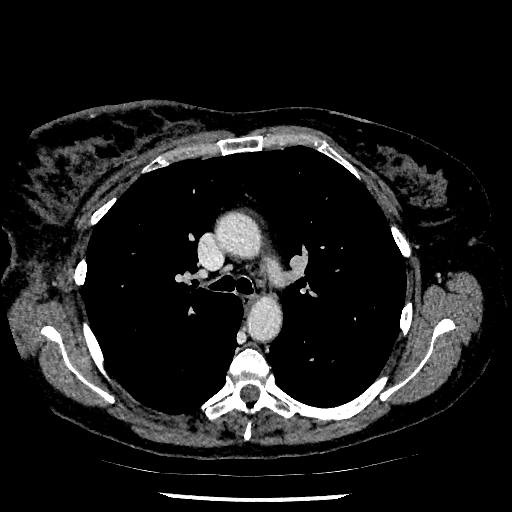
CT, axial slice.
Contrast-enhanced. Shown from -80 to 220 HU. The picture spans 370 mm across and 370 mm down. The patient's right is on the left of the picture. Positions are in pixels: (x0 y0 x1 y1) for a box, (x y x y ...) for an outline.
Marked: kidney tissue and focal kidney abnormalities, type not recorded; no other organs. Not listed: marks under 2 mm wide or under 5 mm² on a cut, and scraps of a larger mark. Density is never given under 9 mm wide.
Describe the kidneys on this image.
This slice is about 18 cm above the level of the kidneys and shows no kidney.